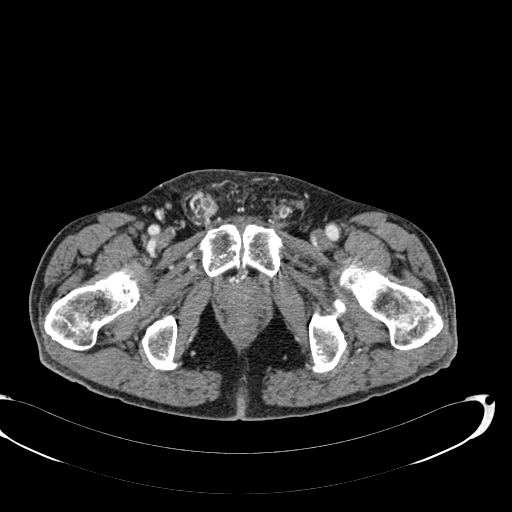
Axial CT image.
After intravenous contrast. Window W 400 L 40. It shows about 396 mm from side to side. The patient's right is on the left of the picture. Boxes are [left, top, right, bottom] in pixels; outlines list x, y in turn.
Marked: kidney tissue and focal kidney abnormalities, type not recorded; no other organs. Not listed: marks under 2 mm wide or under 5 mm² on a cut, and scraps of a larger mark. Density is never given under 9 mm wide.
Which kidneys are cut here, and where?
This slice is about 19 cm below the level of the kidney and shows no kidney.
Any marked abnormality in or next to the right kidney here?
No.
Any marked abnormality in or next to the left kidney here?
No.